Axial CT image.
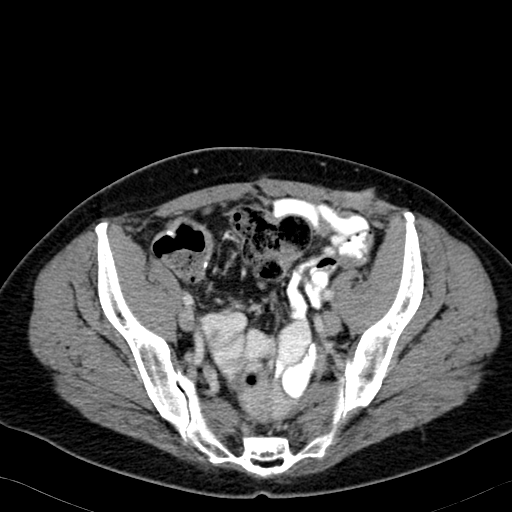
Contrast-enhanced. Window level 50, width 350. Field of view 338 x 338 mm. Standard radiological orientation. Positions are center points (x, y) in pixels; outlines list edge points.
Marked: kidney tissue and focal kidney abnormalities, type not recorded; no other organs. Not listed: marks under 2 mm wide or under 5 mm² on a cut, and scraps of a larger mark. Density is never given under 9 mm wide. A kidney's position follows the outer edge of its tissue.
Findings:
This slice is about 9 cm below the level of the kidneys and shows no kidney.